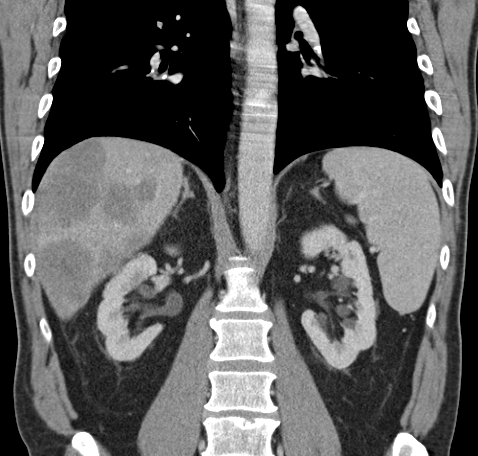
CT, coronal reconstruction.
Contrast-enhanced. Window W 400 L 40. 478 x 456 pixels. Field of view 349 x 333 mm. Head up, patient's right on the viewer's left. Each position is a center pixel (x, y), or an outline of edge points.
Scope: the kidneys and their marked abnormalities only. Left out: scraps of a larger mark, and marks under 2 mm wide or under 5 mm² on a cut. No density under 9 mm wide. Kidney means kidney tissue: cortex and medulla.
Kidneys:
Right kidney tissue: outline (144, 254) (149, 255) (155, 260) (156, 272) (154, 275) (143, 281) (139, 286) (132, 290) (124, 298) (122, 306) (123, 316) (127, 322) (127, 328) (131, 337) (139, 334) (152, 325) (160, 325) (161, 330) (153, 342) (138, 359) (133, 362) (118, 362) (107, 351) (105, 337) (98, 327) (98, 309) (103, 301) (104, 290) (109, 281) (127, 263). Left kidney tissue: outline (323, 226) (334, 226) (349, 241) (355, 241) (359, 243) (364, 252) (368, 270) (370, 272) (376, 306) (376, 331) (374, 341) (371, 347) (363, 351) (357, 357) (356, 360) (345, 370) (335, 369) (326, 362) (318, 349) (312, 343) (302, 325) (302, 315) (310, 309) (318, 317) (318, 320) (327, 335) (335, 341) (339, 341) (344, 336) (346, 329) (351, 328) (357, 318) (357, 289) (354, 286) (353, 282) (344, 275) (338, 252) (332, 248) (328, 251) (322, 252) (316, 258) (306, 258) (302, 252) (301, 241) (304, 235).
- Marked area at the sinus of the left kidney, at center (342, 311); as with every area marked in the sinus, lesion and collecting system are not told apart.
- Area marked in the left renal sinus, at center (341, 282).